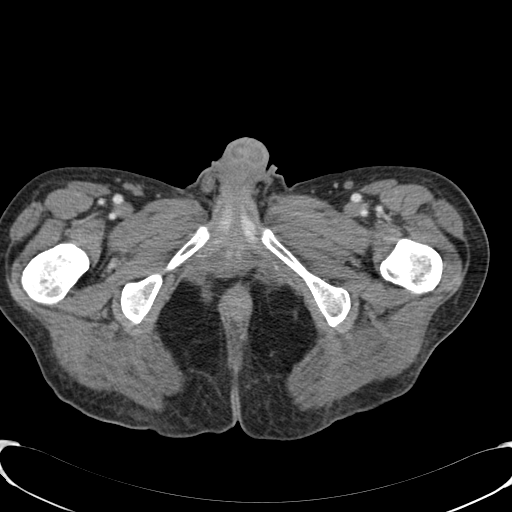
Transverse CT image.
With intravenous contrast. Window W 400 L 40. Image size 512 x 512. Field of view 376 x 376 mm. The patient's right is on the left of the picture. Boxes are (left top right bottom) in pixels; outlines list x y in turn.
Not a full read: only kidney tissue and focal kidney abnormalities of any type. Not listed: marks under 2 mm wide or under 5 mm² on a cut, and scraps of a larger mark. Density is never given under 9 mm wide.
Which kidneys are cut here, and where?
This slice is about 21 cm below the level of the kidneys and shows no kidney.
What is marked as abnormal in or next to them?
None.